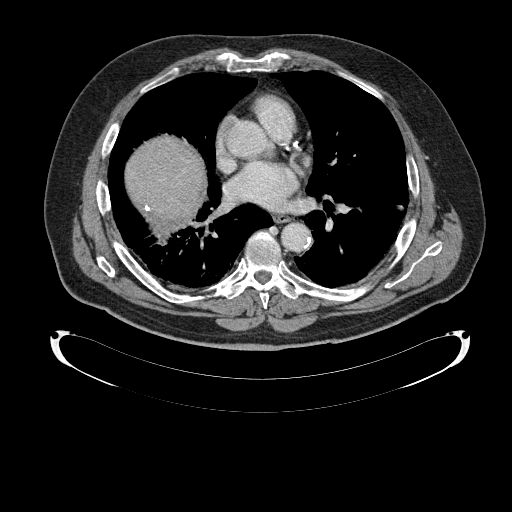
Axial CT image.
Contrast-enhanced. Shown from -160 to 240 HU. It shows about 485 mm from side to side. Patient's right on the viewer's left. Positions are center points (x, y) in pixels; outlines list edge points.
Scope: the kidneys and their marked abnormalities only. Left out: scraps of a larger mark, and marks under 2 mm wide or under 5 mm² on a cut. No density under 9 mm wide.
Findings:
No kidney is on this slice, which lies about 12 cm above the level of the kidneys.